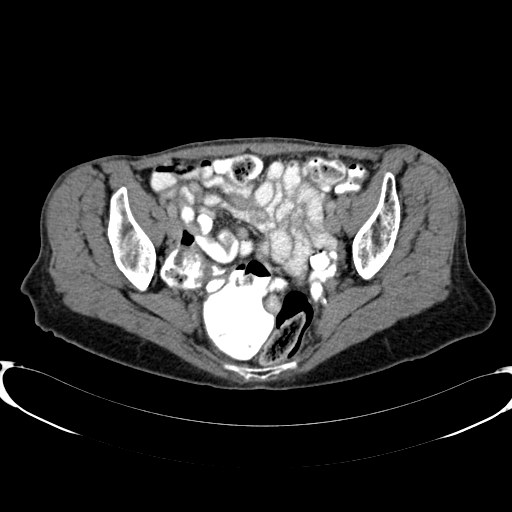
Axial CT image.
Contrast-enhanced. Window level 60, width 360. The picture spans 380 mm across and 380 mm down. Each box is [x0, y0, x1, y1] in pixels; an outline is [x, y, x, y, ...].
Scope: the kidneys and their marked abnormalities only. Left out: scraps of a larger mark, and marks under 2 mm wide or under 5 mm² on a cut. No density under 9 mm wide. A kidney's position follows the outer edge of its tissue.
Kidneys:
The slice lies below the level of the kidneys, by roughly 10 cm; no kidney tissue is cut.